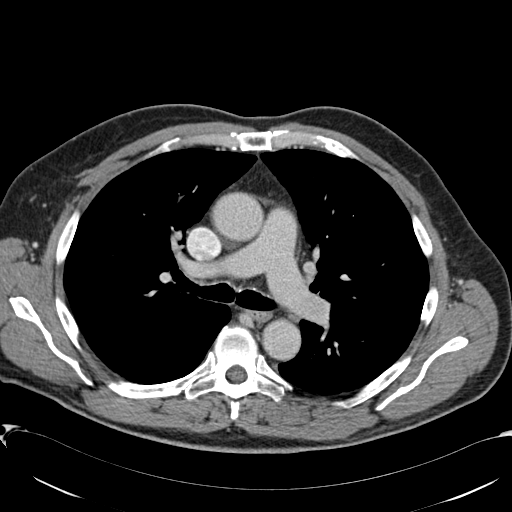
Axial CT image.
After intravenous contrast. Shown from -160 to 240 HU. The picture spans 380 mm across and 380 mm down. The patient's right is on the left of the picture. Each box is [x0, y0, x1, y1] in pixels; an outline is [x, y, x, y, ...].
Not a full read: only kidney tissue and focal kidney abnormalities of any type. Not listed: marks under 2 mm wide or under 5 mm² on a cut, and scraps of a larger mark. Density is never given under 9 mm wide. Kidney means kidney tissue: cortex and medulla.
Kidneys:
No kidney is on this slice, which lies roughly 18 cm above the level of the kidney.